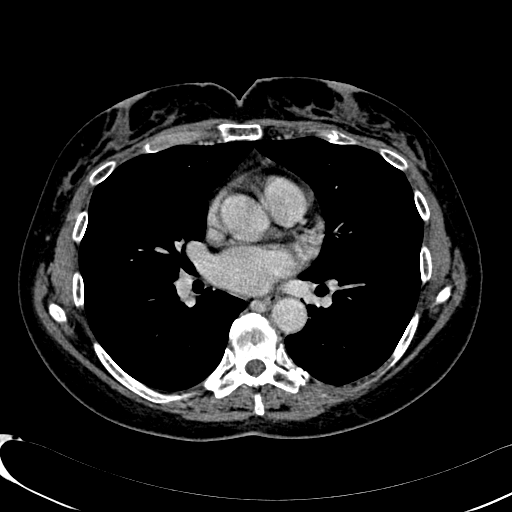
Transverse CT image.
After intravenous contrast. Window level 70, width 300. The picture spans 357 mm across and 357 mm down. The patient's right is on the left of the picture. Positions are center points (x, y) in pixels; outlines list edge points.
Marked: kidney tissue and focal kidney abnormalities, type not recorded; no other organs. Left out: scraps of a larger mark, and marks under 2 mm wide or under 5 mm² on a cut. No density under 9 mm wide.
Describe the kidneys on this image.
No kidney is on this slice, which lies about 12 cm above the level of the kidneys.